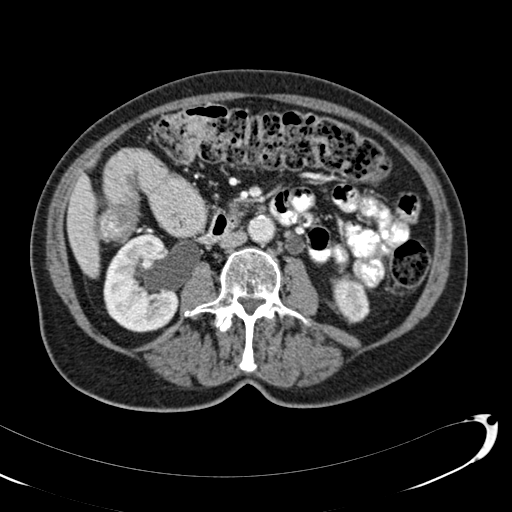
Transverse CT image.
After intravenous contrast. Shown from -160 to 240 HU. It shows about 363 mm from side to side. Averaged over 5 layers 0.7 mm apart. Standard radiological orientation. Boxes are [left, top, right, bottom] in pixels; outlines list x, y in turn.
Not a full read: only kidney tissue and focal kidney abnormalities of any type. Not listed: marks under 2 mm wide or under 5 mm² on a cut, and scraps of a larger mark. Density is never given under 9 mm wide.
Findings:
Right kidney tissue: [102, 232, 180, 333]; the slice crosses its mid portion. Left kidney tissue: [332, 276, 370, 324], cut through its lower pole.
No focal abnormality is marked in either kidney on this image.